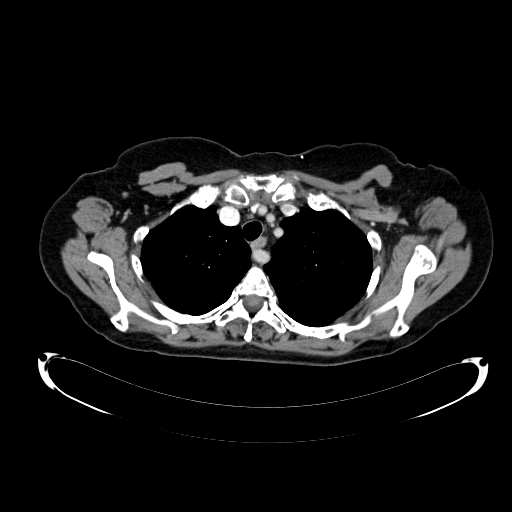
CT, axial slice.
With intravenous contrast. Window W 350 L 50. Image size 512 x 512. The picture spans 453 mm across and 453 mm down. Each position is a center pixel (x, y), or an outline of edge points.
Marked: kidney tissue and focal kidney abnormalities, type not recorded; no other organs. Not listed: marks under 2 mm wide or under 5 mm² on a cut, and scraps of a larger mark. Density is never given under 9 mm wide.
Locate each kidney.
No kidney is on this slice, which lies about 22 cm above the level of the kidneys.
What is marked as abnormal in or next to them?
None.